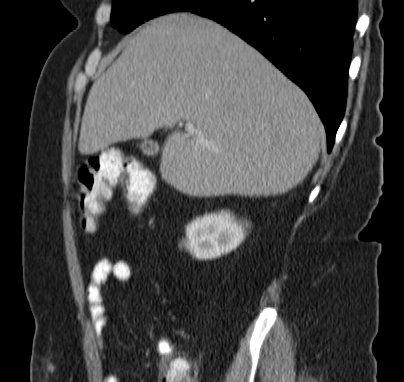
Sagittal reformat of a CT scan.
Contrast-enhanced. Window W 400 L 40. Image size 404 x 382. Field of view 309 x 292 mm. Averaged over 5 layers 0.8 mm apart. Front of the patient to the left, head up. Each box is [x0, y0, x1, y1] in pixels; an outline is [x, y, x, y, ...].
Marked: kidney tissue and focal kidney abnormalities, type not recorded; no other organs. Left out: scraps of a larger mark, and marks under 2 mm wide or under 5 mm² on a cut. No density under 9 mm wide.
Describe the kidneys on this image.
The right renal parenchyma is at [183, 208, 248, 262].
No abnormality is recorded in the right kidney on this cut.